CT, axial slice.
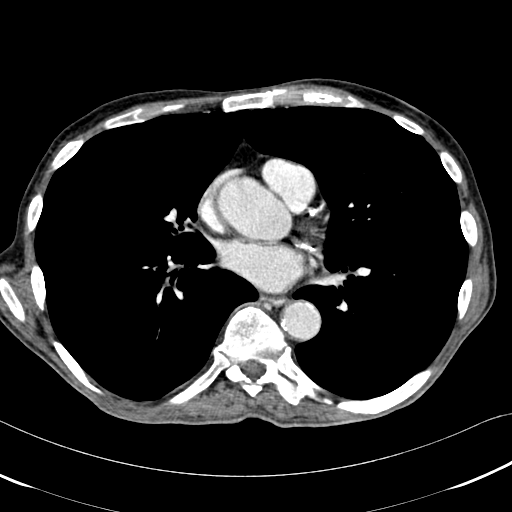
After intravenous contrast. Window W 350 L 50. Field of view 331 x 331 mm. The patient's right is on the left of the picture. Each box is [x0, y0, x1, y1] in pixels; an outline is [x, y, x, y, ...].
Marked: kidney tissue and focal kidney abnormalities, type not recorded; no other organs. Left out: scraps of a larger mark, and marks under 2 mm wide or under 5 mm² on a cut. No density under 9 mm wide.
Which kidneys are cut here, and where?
This slice is about 9 cm above the level of the kidneys and shows no kidney.
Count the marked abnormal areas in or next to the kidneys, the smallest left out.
None.